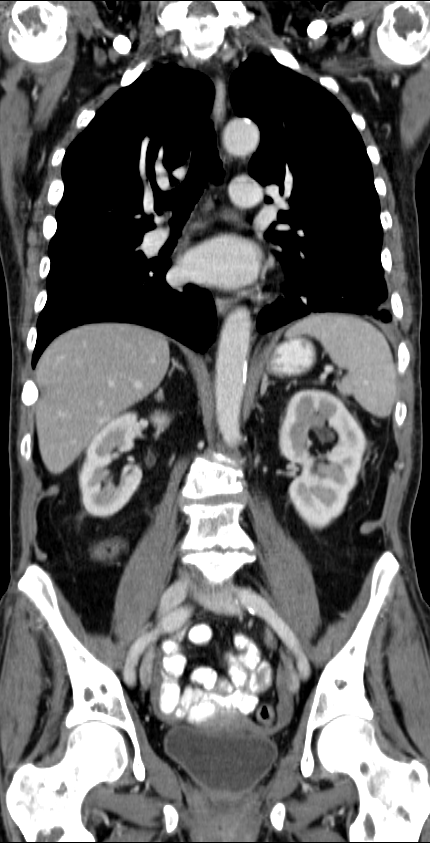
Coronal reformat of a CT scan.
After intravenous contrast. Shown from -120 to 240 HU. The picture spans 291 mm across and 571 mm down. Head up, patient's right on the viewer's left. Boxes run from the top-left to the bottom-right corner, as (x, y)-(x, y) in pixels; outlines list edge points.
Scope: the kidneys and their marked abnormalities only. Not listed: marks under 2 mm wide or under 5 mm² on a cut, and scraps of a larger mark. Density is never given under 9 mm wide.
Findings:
Right kidney tissue: in two parts, outline (124, 414) (135, 414) (139, 421) (147, 421) (147, 424) (141, 429) (137, 438) (134, 440) (132, 448) (127, 452) (123, 452) (110, 463) (103, 483) (105, 485) (107, 483) (113, 483) (115, 486) (117, 486) (120, 482) (126, 466) (130, 463) (138, 465) (141, 470) (141, 482) (139, 484) (137, 491) (119, 513) (115, 514) (110, 518) (95, 518) (86, 512) (82, 504) (82, 493) (80, 489) (80, 472) (85, 460) (88, 446) (95, 435) (111, 420) (116, 419) and (150, 413)-(170, 433). Left kidney tissue: outline (304, 390) (329, 392) (334, 395) (347, 409) (358, 425) (364, 437) (364, 452) (362, 455) (361, 467) (355, 486) (349, 494) (348, 500) (342, 513) (325, 527) (312, 527) (309, 525) (300, 516) (294, 507) (290, 498) (290, 484) (293, 479) (299, 475) (302, 469) (298, 465) (290, 462) (283, 454) (281, 454) (279, 447) (280, 433) (288, 406) (295, 394) (297, 392) (301, 392).
Left renal lesion, at (287, 429)-(300, 435); seen only at its margin on this cut.
No focal abnormality is marked in the right kidney on this image.